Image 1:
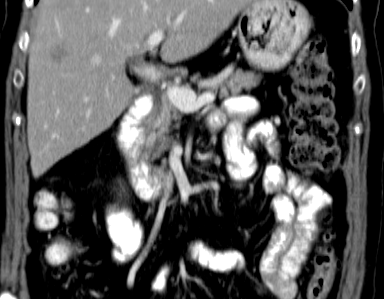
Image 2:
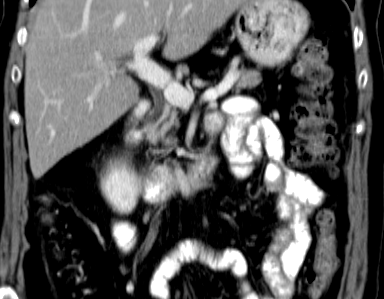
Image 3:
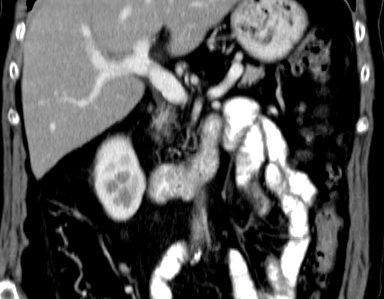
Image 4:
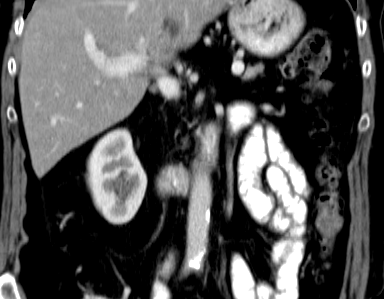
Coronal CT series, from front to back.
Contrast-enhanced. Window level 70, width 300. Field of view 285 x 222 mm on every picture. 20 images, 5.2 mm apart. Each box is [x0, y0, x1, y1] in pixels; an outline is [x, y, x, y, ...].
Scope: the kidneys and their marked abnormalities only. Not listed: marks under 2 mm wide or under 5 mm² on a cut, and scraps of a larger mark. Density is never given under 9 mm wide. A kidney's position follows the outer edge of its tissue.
Right kidney: first seen on image 2. On image 4, right kidney [86, 128, 149, 228]. No abnormality is marked on images 1 to 4.
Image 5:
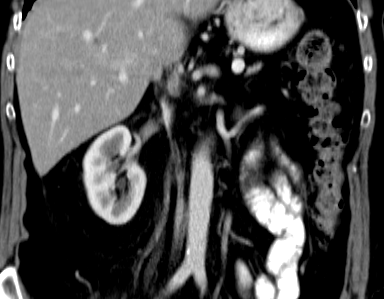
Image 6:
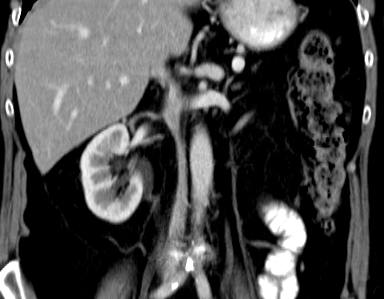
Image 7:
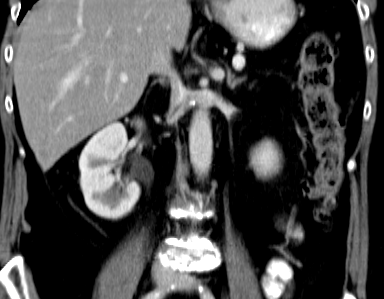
The left kidney comes into view on image 7. On image 7, right kidney [77, 119, 142, 221] and left kidney [249, 138, 282, 180]. Images 5 to 7: no abnormality recorded.
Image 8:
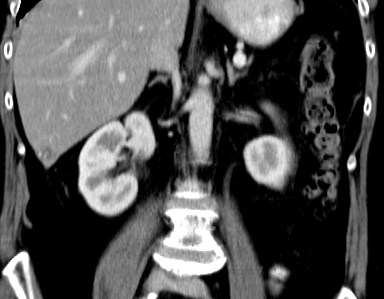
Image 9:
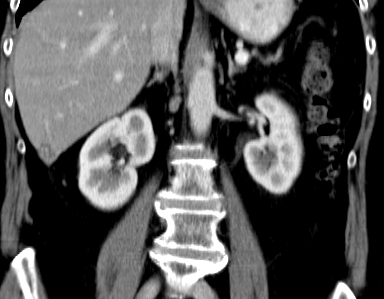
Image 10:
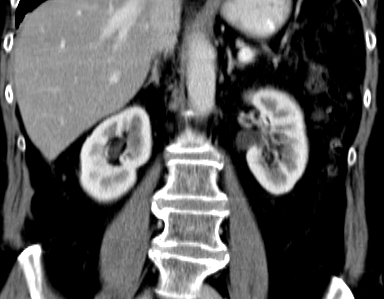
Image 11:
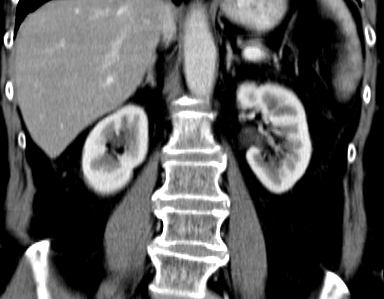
Image 9: right kidney [76, 104, 157, 211] and left kidney [242, 91, 304, 197].
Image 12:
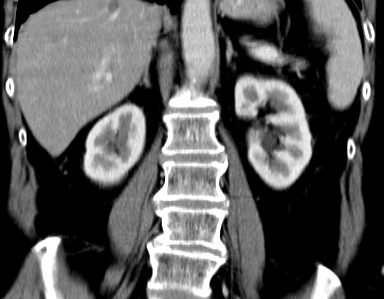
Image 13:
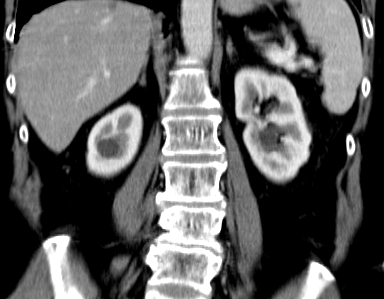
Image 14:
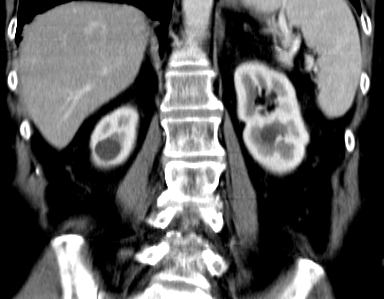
On image 13, right kidney [85, 99, 145, 178] and left kidney [232, 66, 314, 184]. An abnormality on the right continues beyond image 14. The left kidney shows an abnormality that goes on past image 14.
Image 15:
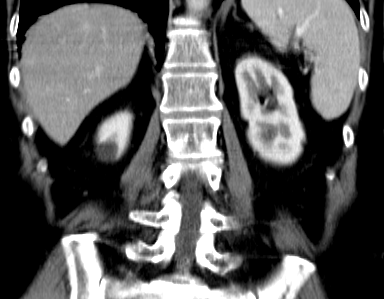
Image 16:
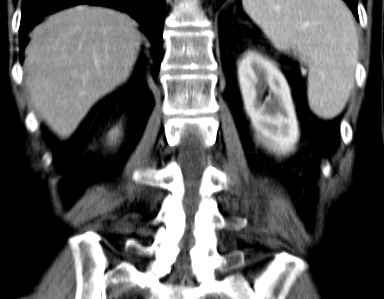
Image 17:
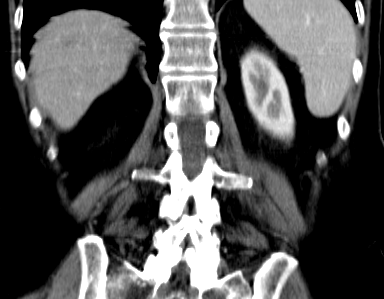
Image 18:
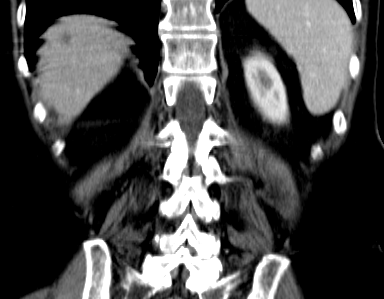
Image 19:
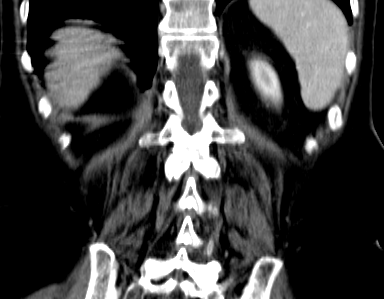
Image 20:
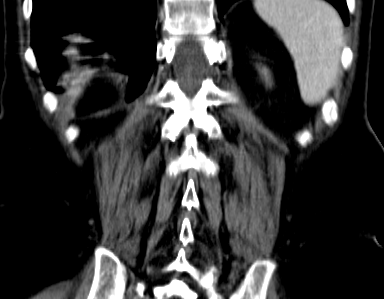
Image 15: right kidney outline [124, 112, 130, 113, 132, 115, 133, 125, 130, 139, 127, 145, 127, 149, 121, 154, 120, 157, 116, 158, 118, 150, 116, 143, 112, 140, 109, 140, 98, 145, 98, 136, 104, 120, 119, 113] and left kidney [233, 52, 307, 167]. Abnormality of the right kidney, posterior part, at the junction of the interpolar region and upper pole, 20 x 18 mm, on images 12 to 15, widest on image 14 at [94, 136, 122, 162]; about 15 HU inside, near water density, hypodense to the adjacent parenchyma (150 HU). 19 x 16 mm abnormality of the left kidney, posteromedial interpolar region, seen from image 12 to 15; on image 13 it is at [258, 123, 284, 149]; average density 10 HU, close to water in density, lower than the kidney tissue beside it (about 110 HU). Right kidney: last seen on image 15. The left kidney ends on image 19.
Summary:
The right kidney measures about 10.5 cm from pole to pole (tissue volume about 130 mL), with one marked abnormality.
The left kidney measures about 12 cm from pole to pole (tissue volume about 140 mL), with one marked abnormality seen on these images.